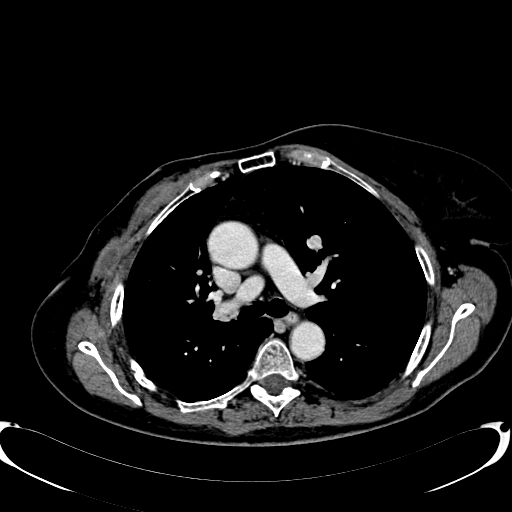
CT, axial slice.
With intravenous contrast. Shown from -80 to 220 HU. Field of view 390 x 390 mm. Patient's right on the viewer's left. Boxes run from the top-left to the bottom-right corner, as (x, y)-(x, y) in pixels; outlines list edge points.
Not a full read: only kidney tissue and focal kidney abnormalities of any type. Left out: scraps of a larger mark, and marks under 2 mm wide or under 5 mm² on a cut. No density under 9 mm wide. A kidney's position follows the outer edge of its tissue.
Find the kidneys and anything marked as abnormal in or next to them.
This slice is roughly 17 cm above the level of the kidney and shows no kidney.